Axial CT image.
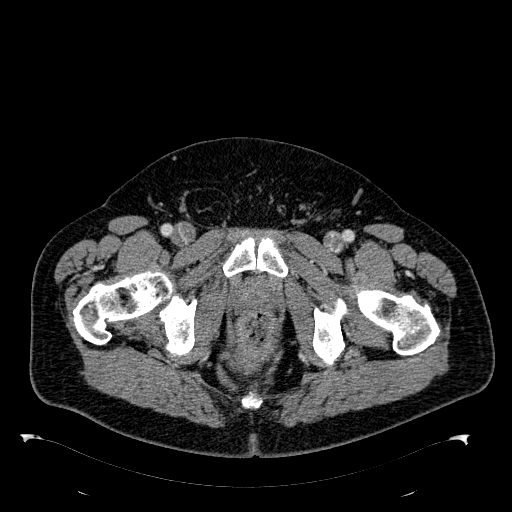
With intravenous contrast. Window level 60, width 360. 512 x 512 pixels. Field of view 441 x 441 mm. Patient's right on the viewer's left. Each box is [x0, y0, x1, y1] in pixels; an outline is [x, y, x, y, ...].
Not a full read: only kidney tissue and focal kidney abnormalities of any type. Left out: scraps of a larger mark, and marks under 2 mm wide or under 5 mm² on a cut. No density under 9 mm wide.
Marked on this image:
The slice lies below the level of the kidneys, by roughly 21 cm; no kidney tissue is cut.